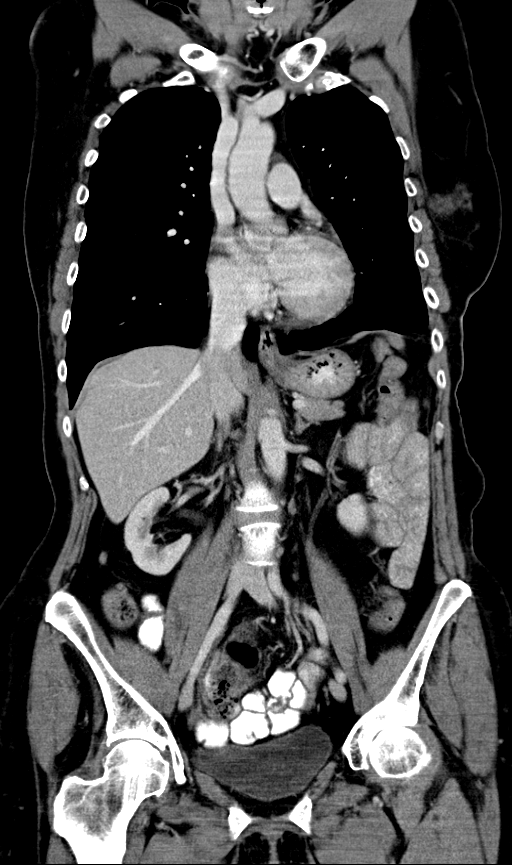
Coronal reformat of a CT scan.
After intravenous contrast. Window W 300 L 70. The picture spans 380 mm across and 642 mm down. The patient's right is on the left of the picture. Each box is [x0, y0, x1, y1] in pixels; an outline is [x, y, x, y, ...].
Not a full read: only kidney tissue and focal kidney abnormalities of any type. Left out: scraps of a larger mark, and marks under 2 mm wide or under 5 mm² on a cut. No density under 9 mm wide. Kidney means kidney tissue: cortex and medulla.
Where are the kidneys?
Right kidney tissue: [123, 485, 193, 578]. Left kidney tissue: [336, 493, 370, 535].
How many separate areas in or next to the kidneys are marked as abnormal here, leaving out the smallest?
None.
No focal abnormality is marked in either kidney on this image.